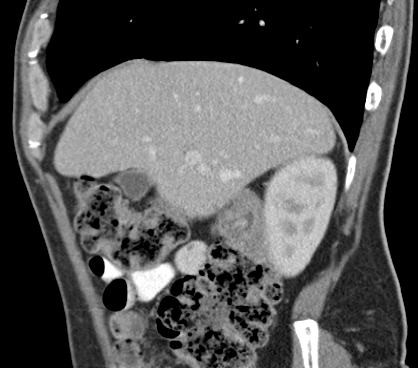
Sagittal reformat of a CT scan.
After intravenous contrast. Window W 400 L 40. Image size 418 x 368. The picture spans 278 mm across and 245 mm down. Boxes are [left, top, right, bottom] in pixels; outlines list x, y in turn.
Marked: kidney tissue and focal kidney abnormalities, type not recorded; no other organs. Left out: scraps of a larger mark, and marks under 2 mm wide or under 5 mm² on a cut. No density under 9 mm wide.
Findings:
Right kidney [261, 155, 340, 279].
The right kidney shows no marked abnormality here.